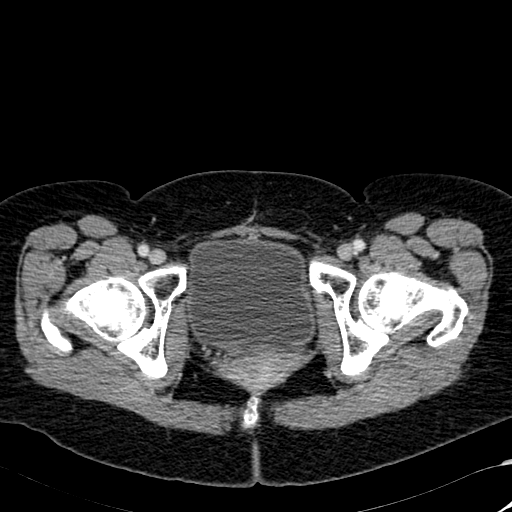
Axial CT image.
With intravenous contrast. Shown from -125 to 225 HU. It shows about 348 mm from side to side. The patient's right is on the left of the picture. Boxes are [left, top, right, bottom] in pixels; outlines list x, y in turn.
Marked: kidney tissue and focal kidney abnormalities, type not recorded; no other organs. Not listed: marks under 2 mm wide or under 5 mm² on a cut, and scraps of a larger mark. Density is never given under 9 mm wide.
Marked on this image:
No kidney is on this slice, which lies about 15 cm below the level of the kidneys.